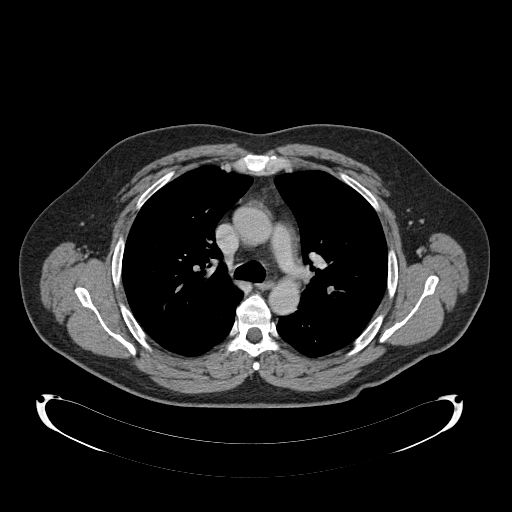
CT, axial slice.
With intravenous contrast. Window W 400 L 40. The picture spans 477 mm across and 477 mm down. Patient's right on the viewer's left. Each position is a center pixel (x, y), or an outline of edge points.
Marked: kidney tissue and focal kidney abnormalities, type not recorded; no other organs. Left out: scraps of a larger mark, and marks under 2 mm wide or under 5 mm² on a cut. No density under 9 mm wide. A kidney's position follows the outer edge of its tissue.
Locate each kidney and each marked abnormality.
This slice is roughly 18 cm above the level of the kidneys and shows no kidney.